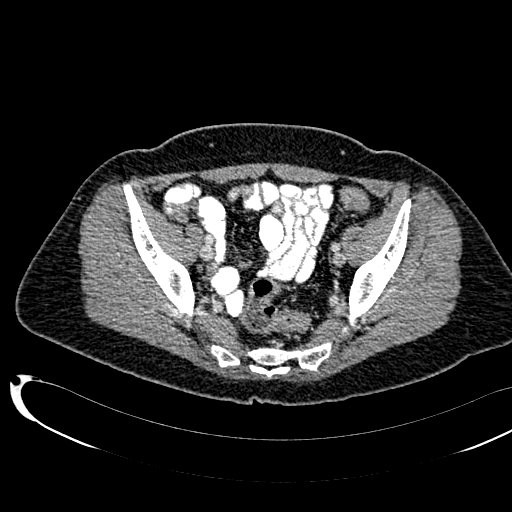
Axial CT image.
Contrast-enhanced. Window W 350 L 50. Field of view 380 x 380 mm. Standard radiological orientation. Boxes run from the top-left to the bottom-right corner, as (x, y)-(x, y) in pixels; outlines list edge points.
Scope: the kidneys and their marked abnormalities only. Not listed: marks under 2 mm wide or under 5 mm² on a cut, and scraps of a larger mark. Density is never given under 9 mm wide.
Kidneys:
This slice is about 11 cm below the level of the kidneys and shows no kidney.